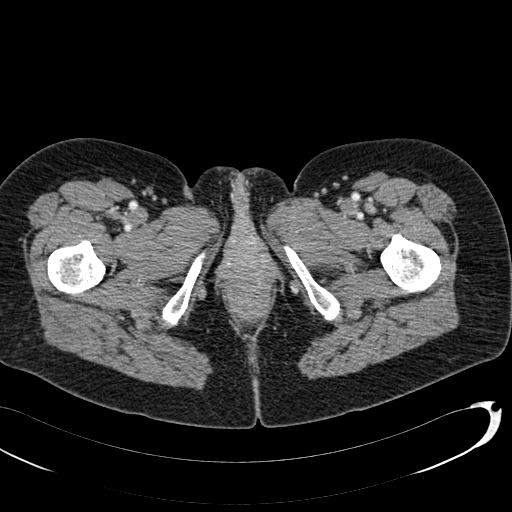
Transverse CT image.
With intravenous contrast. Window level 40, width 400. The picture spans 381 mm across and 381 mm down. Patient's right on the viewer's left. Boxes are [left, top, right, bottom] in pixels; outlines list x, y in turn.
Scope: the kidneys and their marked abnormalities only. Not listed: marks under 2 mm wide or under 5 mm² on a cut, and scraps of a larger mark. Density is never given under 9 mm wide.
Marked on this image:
No kidney is on this slice, which lies about 20 cm below the level of the kidneys.